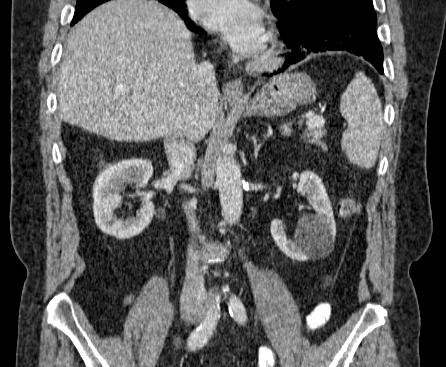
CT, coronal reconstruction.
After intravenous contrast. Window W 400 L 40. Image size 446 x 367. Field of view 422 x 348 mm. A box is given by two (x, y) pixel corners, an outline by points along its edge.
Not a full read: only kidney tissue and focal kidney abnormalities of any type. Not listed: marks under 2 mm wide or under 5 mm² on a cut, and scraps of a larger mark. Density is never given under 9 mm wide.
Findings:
Right kidney (91, 156)-(157, 241). Left kidney tissue: in two parts, outline (274, 219) (281, 220) (285, 228) (285, 232) (289, 236) (290, 236) (297, 231) (291, 241) (300, 250) (305, 253) (308, 257) (307, 260) (305, 261) (292, 260) (280, 249) (274, 241) (271, 234) (270, 229) (271, 223) (272, 220) and outline (303, 171) (313, 171) (322, 179) (325, 185) (332, 206) (334, 221) (337, 228) (337, 234) (335, 237) (331, 233) (331, 225) (315, 215) (313, 205) (308, 198) (297, 190).
48 mm focal abnormality of the left kidney, lateral lower pole, outline (300, 214) (316, 215) (331, 224) (331, 232) (333, 234) (335, 244) (333, 250) (329, 255) (322, 260) (312, 260) (308, 258) (291, 242) (297, 232) (297, 225) (301, 217); about 10 HU inside, lower than the kidney tissue beside it (about 100 HU).
No focal abnormality is marked in the right kidney on this image.